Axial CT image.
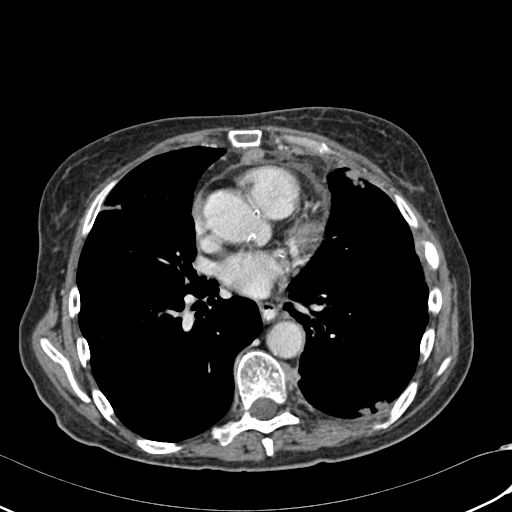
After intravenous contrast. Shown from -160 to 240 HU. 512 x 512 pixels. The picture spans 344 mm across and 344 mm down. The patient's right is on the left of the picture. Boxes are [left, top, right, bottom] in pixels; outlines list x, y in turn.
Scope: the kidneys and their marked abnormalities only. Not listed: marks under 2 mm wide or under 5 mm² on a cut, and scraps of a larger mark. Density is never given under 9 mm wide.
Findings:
No kidney is on this slice, which lies roughly 10 cm above the level of the kidneys.